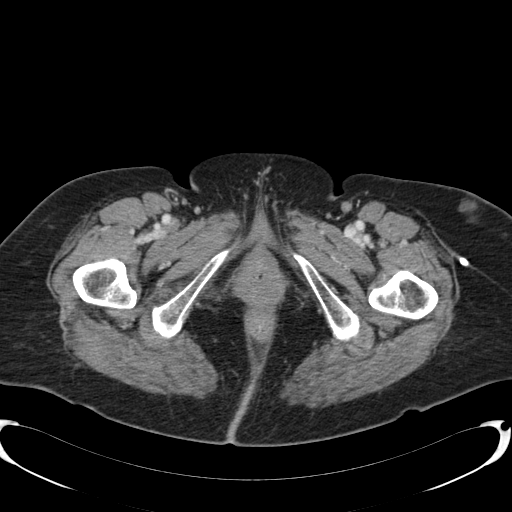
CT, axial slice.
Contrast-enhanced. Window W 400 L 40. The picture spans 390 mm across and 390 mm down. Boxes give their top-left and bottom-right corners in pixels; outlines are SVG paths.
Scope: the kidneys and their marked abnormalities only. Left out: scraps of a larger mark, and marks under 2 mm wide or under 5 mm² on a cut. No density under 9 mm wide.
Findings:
No kidney is on this slice, which lies roughly 22 cm below the level of the kidney.